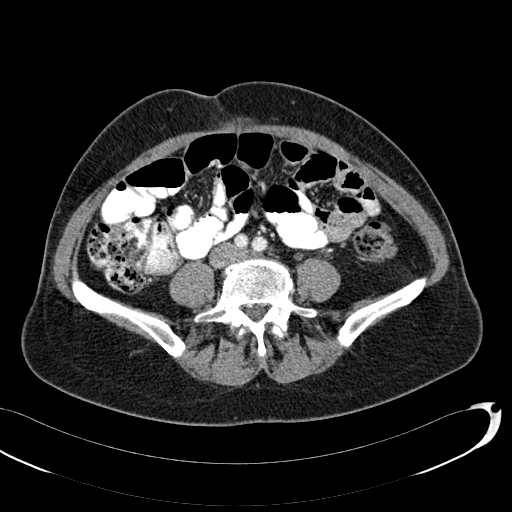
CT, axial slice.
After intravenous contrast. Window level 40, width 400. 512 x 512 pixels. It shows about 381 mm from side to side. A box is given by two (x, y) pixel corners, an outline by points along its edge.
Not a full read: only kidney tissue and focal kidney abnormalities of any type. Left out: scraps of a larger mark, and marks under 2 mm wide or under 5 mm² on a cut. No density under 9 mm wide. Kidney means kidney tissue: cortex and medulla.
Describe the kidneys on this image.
The slice lies below the level of the kidneys, by about 3 cm; no kidney tissue is cut.